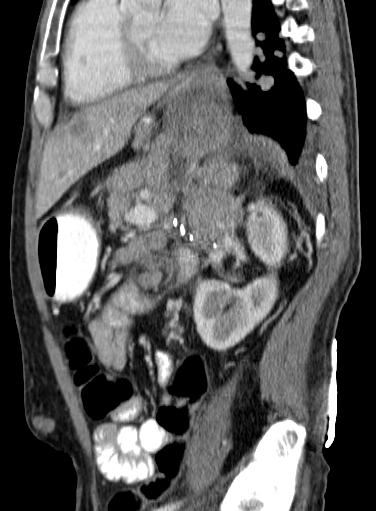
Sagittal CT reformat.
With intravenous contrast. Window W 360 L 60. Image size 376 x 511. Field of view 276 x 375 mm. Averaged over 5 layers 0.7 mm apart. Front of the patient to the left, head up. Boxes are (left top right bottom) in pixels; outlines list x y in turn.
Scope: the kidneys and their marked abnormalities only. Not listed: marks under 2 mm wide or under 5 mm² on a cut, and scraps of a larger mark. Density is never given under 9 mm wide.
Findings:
Left kidney tissue: in two parts, outline (267 274 273 274 273 280 277 284 277 289 275 292 275 303 268 313 259 320 254 327 237 343 231 347 223 351 219 351 207 345 200 335 200 332 197 328 198 326 195 321 194 306 200 282 212 280 214 282 227 284 233 288 246 288 249 284 252 284 256 279) and outline (259 204 266 204 276 212 276 214 283 224 282 230 285 233 285 253 283 255 283 259 272 268 267 266 259 258 254 251 252 246 253 245 250 241 251 236 249 234 249 223 251 221 251 211).
- Lesion of the left kidney, at (256 211 263 217); smaller than 5 mm in this plane.